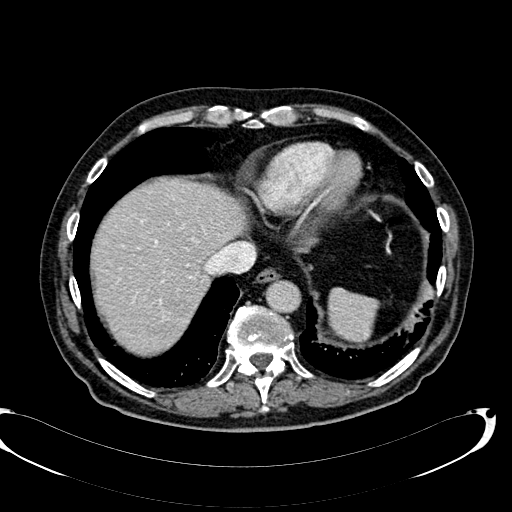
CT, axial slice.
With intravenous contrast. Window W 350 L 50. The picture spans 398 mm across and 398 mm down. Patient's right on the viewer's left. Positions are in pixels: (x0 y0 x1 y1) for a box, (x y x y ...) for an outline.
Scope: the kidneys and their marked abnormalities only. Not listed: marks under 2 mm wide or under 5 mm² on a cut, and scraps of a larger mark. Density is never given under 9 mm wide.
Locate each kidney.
No kidney is on this slice, which lies roughly 6 cm above the level of the kidneys.
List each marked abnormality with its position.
None.